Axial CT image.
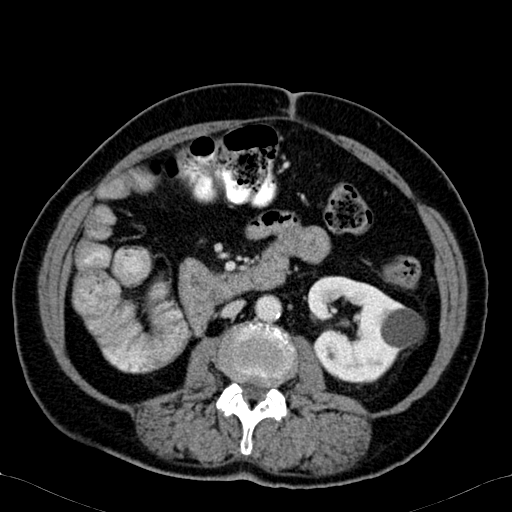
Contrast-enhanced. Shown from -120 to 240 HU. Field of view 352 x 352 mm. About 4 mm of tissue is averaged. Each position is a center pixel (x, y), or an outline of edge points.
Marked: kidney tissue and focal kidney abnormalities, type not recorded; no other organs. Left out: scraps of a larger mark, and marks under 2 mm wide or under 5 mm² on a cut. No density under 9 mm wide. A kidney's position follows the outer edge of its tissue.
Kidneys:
There is no right kidney. Left kidney tissue: outline (331, 276) (346, 277) (356, 282) (374, 286) (383, 291) (402, 308) (391, 311) (387, 314) (381, 326) (381, 335) (385, 342) (392, 347) (398, 348) (400, 352) (387, 370) (378, 379) (374, 381) (355, 383) (338, 379) (331, 375) (323, 367) (317, 358) (315, 352) (315, 342) (326, 328) (332, 328) (345, 336) (350, 341) (355, 340) (356, 342) (360, 334) (362, 326) (362, 312) (344, 298) (333, 301) (329, 306) (331, 316) (322, 319) (316, 316) (308, 305) (308, 294) (313, 286) (320, 280), at the level of its interpolar region.
[{"finding": "lesion", "kidney": "left", "site": "posteromedial part", "size": "6 mm", "location": "center (331, 355)"},
{"finding": "lesion", "kidney": "left", "site": "lateral part", "size": "30 mm", "density": "mean about 5 HU, near water density, darker than the nearby kidney tissue (about 180 HU)", "location": "outline (406, 306) (421, 317) (424, 323) (424, 334) (422, 339) (416, 343) (412, 344) (403, 350) (399, 350) (385, 343) (381, 336) (381, 325) (386, 314) (390, 311) (400, 309)"}]